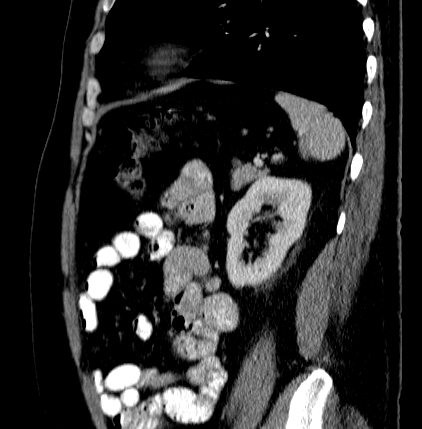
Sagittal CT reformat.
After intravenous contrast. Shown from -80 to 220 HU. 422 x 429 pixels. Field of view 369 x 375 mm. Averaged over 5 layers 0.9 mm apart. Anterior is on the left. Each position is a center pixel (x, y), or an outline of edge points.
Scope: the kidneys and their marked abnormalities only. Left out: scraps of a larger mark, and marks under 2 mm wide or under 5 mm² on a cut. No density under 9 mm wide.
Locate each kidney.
Left kidney tissue: outline (266, 176) (273, 176) (284, 180) (298, 180) (306, 182) (308, 184) (311, 191) (311, 200) (307, 213) (307, 221) (303, 230) (293, 242) (289, 252) (272, 275) (262, 281) (251, 283) (244, 286) (235, 286) (228, 274) (228, 216) (230, 215) (233, 206) (237, 204) (245, 196) (252, 185) (261, 178).
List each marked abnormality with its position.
No focal abnormality is marked in the left kidney on this image.